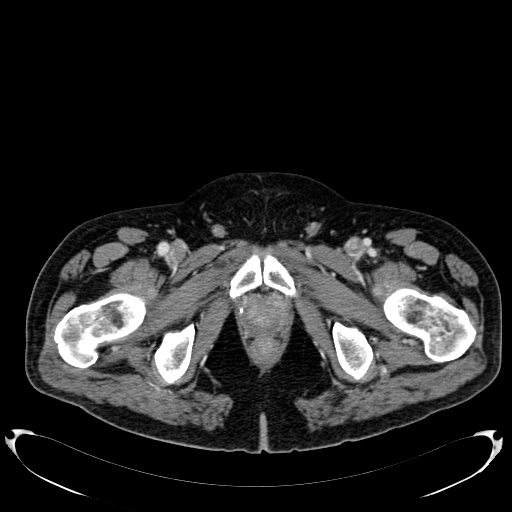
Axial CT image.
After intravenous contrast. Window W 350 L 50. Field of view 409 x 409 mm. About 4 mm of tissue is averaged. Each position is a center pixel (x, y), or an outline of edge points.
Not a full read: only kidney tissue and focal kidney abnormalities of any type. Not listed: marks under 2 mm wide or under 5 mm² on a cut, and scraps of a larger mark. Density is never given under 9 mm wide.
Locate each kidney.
This slice is roughly 22 cm below the level of the kidneys and shows no kidney.
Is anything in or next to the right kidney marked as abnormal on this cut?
No.
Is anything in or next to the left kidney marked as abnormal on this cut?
No.